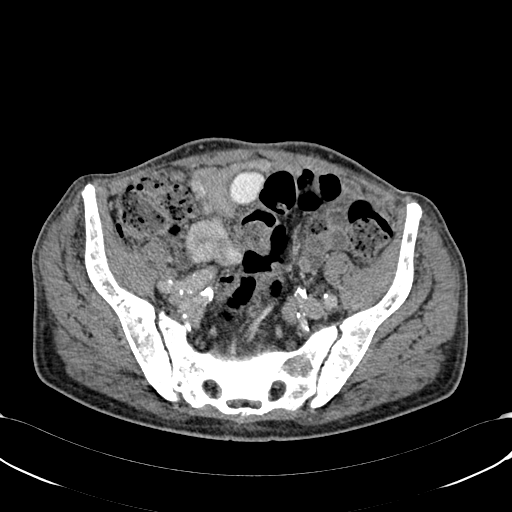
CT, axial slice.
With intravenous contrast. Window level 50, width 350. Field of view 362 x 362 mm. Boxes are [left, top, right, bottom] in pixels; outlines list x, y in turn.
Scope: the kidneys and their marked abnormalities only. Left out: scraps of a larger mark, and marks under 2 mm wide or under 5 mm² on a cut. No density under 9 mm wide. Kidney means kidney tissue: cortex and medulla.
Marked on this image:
The slice lies below the level of the kidneys, by about 8 cm; no kidney tissue is cut.